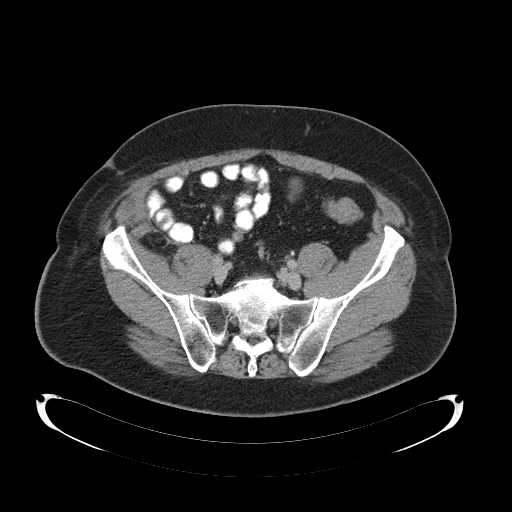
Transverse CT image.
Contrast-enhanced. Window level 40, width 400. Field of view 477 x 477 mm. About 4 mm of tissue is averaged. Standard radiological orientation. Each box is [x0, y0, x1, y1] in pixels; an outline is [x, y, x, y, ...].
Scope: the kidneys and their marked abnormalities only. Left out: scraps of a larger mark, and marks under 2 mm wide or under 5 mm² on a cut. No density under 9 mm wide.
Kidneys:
The slice lies below the level of the kidneys, by roughly 11 cm; no kidney tissue is cut.